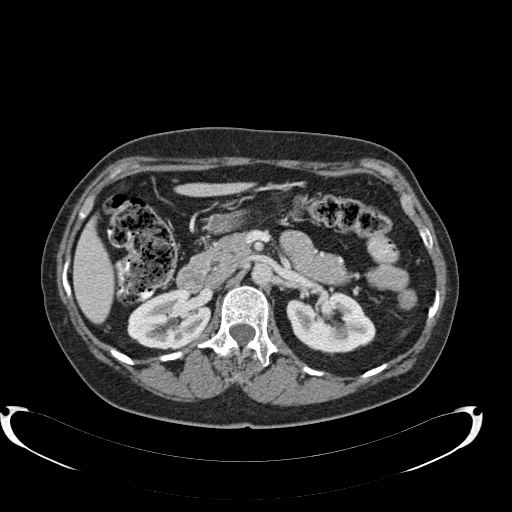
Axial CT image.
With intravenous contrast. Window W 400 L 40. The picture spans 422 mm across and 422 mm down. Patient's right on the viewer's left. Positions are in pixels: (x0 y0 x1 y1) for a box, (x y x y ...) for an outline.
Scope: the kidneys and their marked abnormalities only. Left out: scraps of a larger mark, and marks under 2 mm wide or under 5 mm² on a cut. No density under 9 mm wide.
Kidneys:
Right kidney tissue: outline (177 290 187 291 189 295 189 301 183 308 183 310 185 312 190 312 202 307 206 307 210 311 209 323 207 324 198 339 177 349 142 346 139 342 133 340 129 334 129 322 131 314 137 308 139 308 144 303 152 300 153 298); the slice crosses its middle third. Left kidney tissue: outline (335 294 347 295 353 298 355 301 357 301 358 304 362 307 366 316 374 325 374 339 367 343 366 345 360 346 354 349 353 351 330 353 318 351 317 349 313 349 307 346 295 335 288 314 286 313 286 306 291 300 301 301 306 305 311 306 314 309 315 316 323 320 324 323 334 326 335 328 340 328 343 325 341 315 337 312 330 298 332 295), at the level of its middle third.
No focal abnormality is recorded in either kidney on this cut.